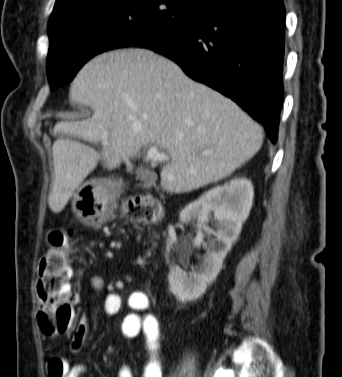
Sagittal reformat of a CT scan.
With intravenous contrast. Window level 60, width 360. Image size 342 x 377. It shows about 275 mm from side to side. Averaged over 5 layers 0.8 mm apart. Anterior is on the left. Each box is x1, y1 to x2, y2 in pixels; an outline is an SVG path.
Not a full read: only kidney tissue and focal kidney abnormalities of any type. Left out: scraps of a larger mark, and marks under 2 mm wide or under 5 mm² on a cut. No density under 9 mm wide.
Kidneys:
Right kidney x1=167 y1=176 x2=256 y2=305.
Lesion of the right kidney, at x1=194 y1=267 x2=201 y2=274; only its edge is cut here. The right kidney has a lesion of 6 mm, lower pole, at x1=206 y1=281 x2=215 y2=287. Lesion of the right kidney, mid portion, 10 mm, at x1=213 y1=239 x2=227 y2=252; attenuation near 10 HU, near water density. Lesion of the right kidney, at x1=225 y1=182 x2=232 y2=188; under 5 mm on this cut. Lesion of the right kidney, mid portion, 6 mm, at x1=226 y1=229 x2=235 y2=237.